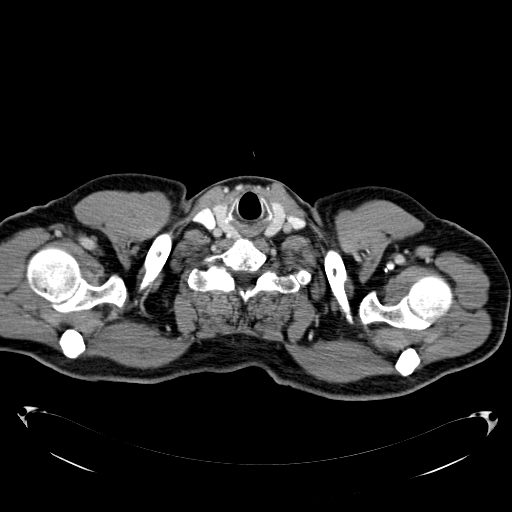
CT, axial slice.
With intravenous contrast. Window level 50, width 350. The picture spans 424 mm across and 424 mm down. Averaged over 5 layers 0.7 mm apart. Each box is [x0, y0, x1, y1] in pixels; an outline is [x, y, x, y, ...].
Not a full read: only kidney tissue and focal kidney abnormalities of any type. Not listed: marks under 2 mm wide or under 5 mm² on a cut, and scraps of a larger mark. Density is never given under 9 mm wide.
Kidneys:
This slice is about 29 cm above the level of the kidney and shows no kidney.